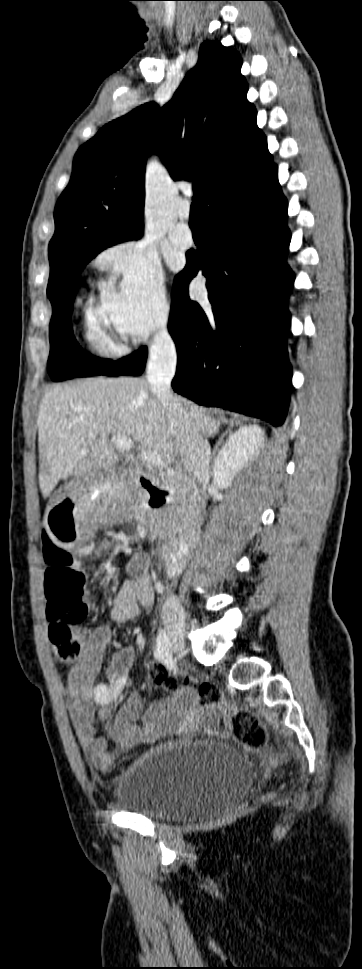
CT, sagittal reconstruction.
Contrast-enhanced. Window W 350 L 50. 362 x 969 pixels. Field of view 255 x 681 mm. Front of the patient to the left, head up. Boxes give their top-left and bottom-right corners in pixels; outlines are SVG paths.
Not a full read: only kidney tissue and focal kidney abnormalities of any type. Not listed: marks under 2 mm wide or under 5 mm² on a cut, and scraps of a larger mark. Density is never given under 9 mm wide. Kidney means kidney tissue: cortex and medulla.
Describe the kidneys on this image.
The right renal parenchyma is at x1=212 y1=423 x2=267 y2=491.
The right kidney shows no marked lesion here.